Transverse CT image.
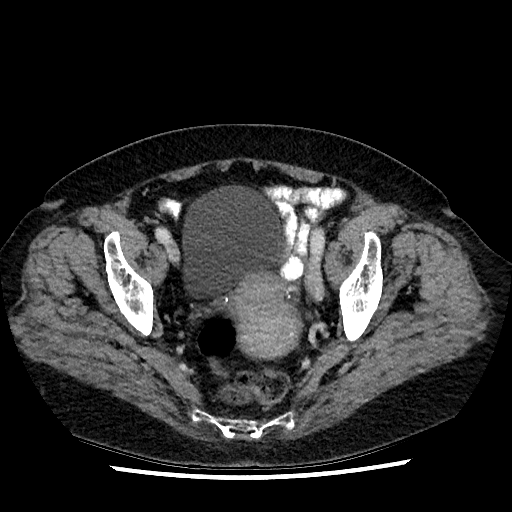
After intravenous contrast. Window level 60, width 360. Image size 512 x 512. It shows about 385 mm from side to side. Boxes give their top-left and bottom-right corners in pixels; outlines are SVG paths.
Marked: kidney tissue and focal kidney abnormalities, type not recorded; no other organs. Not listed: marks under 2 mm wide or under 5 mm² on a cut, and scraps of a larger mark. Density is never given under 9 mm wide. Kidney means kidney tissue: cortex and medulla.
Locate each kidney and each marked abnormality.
The slice lies below the level of the kidneys, by about 14 cm; no kidney tissue is cut.